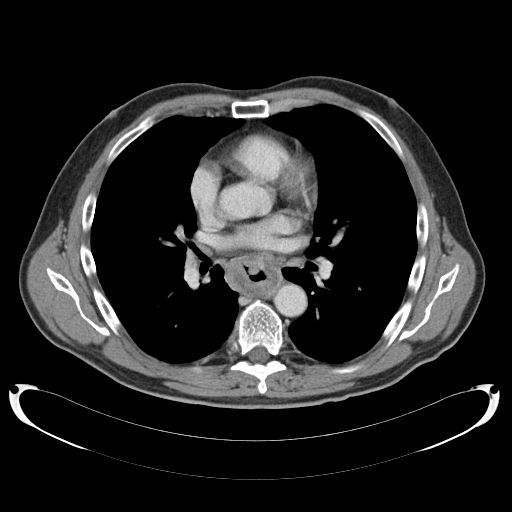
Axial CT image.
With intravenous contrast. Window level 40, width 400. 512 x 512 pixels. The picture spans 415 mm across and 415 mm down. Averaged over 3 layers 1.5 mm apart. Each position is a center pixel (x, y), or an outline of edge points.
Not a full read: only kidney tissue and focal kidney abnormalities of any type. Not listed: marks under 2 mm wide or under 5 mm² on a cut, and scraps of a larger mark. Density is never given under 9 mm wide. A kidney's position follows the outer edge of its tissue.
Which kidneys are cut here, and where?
No kidney is on this slice, which lies about 12 cm above the level of the kidneys.
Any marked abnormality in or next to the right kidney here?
No.
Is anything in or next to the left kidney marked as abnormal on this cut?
No.